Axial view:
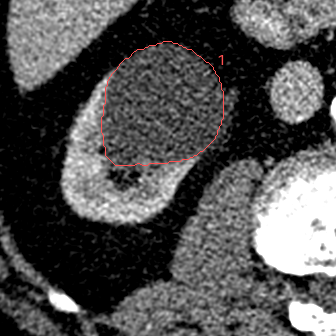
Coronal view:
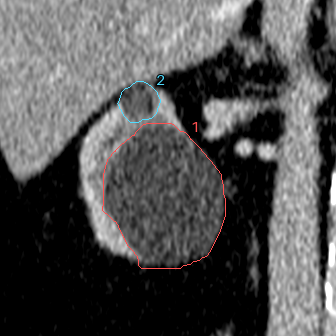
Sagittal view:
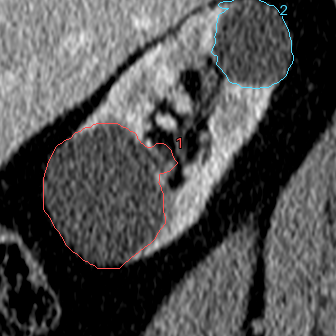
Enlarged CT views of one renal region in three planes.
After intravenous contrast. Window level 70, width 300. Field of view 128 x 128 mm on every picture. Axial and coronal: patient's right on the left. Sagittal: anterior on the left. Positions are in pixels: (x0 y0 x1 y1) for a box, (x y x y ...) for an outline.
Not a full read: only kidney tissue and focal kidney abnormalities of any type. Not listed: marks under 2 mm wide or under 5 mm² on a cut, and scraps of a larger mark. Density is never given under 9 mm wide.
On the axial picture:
Right kidney tissue: outline (107 76 111 78 107 88 107 104 105 106 105 116 103 118 103 132 105 135 107 155 116 164 134 164 137 162 147 164 149 162 167 162 169 160 180 160 194 155 196 156 193 166 177 180 175 190 158 211 156 216 137 226 118 226 109 222 103 222 91 214 83 214 75 210 68 203 66 197 62 195 62 175 64 172 66 147 70 148 74 144 74 141 70 136 72 134 72 130 97 88).
1. The right kidney has a lesion of 52 by 45 mm, anteromedial part, average density 10 HU, near water density.
Marked but not outlined on the picture:
Lesion of the right kidney, at (66 136 76 150); only its edge is cut here.
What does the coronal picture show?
Right kidney tissue: outline (160 95 168 98 174 104 175 110 173 112 183 126 184 132 180 133 173 126 169 125 148 125 143 127 135 137 128 141 113 155 108 163 105 174 104 210 119 223 128 243 139 256 139 261 136 261 127 256 120 255 103 245 96 226 88 211 80 180 81 151 85 138 95 123 109 109 115 105 120 105 128 118 132 121 138 121 142 118 150 117 156 111).
1. 55 by 46 mm lesion of the right kidney, medial part.
2. 15 by 14 mm lesion of the right kidney.
Marked but not outlined on the picture:
Right renal lesion, at (87 169 99 185); seen only at its margin on this cut.
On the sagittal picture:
Right kidney tissue: in two parts, outline (218 7 229 7 229 11 220 17 218 25 218 41 214 52 220 56 219 61 203 62 194 67 174 85 162 101 158 102 152 108 147 118 147 125 144 134 144 138 151 146 150 149 142 146 136 140 133 134 119 126 95 126 92 129 82 129 87 121 96 115 101 104 109 97 123 76 146 52 172 35 192 16 199 15 204 11 210 11) and outline (219 67 225 71 232 81 238 82 244 86 267 86 274 82 278 82 279 85 268 100 265 113 252 136 234 156 220 175 219 179 213 184 203 203 199 218 161 247 156 248 142 256 133 263 127 263 130 256 150 242 164 222 164 218 162 215 162 194 157 183 158 174 160 172 163 173 165 186 167 188 184 188 187 184 188 175 209 157 210 114 214 105 220 99 225 85 218 73).
1. The right kidney has a lesion of 54 by 52 mm, anterior lower third.
2. Right renal lesion, partly outside the picture.
Axial (101 41 224 166), coronal (102 123 226 269) and sagittal (43 123 178 269) show the same lesion: right kidney, anteromedial lower third, transverse 46 mm, AP 50 mm, craniocaudal 54 mm.